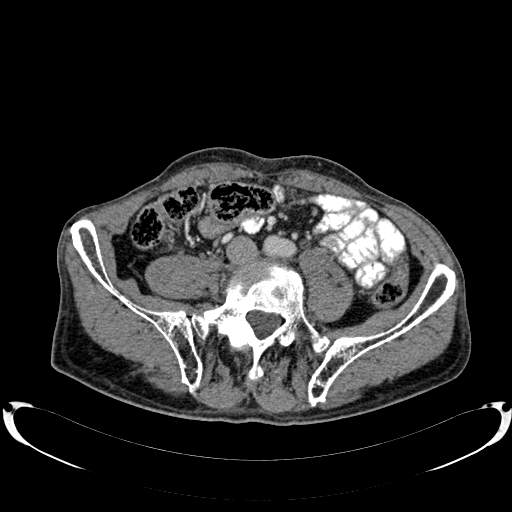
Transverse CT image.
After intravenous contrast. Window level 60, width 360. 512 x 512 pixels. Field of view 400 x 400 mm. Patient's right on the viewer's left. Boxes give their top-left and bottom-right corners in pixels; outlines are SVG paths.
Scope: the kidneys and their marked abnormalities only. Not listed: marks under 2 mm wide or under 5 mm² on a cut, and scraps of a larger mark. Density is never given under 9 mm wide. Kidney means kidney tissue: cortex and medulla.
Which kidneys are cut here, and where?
No kidney is on this slice, which lies about 3 cm below the level of the kidneys.
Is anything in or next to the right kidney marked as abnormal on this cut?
No.
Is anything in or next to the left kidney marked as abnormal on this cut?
No.